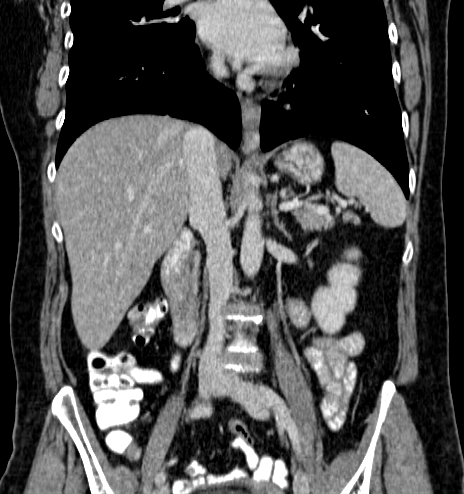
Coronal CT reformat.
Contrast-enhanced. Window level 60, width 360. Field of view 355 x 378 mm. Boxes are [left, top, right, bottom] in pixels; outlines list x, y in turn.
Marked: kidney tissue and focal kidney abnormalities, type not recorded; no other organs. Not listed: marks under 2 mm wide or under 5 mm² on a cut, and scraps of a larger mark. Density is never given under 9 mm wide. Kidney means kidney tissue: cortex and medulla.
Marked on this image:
The right kidney is not seen on this cut. Left kidney [311, 262, 360, 335].
The left kidney shows no marked focal lesion here.